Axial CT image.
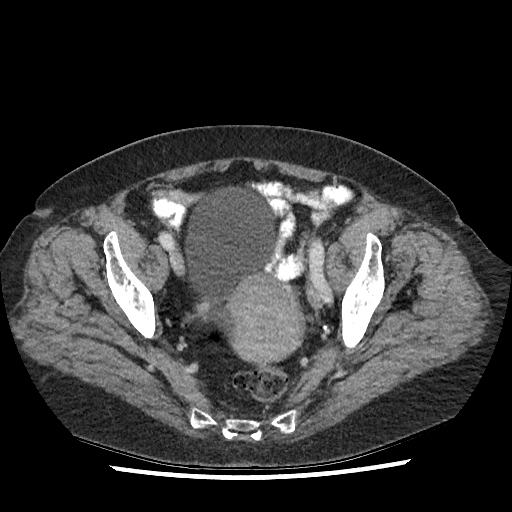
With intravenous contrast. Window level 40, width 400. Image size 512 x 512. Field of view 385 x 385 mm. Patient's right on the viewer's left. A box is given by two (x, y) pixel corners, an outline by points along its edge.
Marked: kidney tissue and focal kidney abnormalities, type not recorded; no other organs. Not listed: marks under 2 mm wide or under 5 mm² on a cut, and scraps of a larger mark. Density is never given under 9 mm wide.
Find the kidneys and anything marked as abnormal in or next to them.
The slice lies below the level of the kidneys, by roughly 13 cm; no kidney tissue is cut.